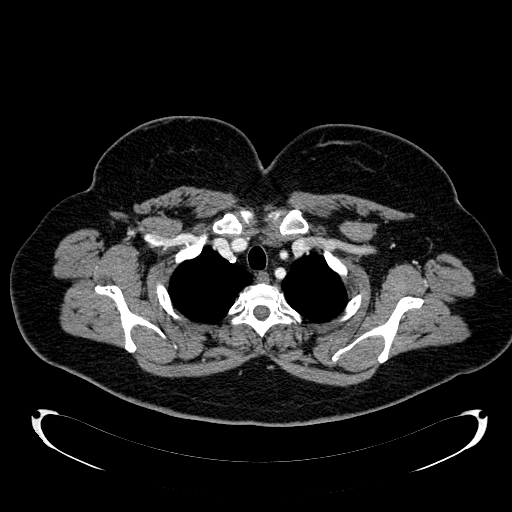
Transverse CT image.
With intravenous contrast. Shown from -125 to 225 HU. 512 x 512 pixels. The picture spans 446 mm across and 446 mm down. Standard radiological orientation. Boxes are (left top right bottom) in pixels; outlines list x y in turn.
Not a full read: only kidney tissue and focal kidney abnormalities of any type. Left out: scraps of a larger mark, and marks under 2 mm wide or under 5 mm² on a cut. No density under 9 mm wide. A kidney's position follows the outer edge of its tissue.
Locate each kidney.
This slice is about 24 cm above the level of the kidneys and shows no kidney.
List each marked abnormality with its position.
None.